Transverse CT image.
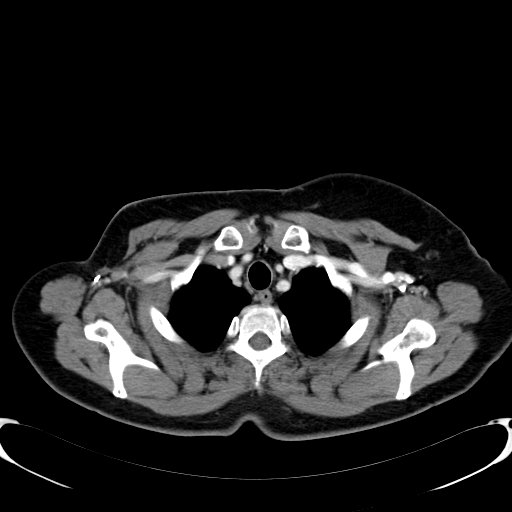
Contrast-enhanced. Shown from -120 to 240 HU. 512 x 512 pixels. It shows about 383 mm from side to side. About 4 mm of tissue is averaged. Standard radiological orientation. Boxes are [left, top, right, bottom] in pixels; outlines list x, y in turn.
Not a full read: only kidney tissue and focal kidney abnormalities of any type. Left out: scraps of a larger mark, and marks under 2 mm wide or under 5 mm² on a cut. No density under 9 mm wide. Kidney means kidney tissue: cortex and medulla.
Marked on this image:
This slice is about 24 cm above the level of the kidneys and shows no kidney.